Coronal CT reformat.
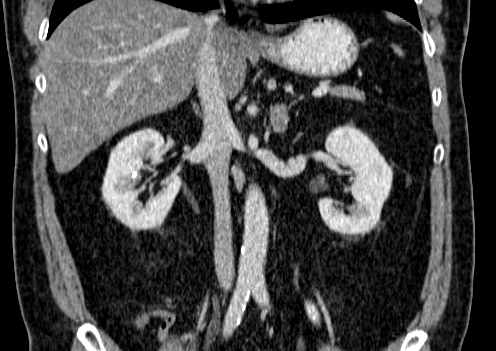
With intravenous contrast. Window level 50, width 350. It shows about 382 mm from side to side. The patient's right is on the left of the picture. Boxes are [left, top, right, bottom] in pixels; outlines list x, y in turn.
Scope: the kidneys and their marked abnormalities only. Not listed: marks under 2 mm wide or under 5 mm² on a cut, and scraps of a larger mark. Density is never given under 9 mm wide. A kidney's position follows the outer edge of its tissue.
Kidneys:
Right kidney tissue: [100, 127, 184, 232]. Left kidney tissue: [316, 125, 395, 236].
No focal abnormality is marked in either kidney on this image.